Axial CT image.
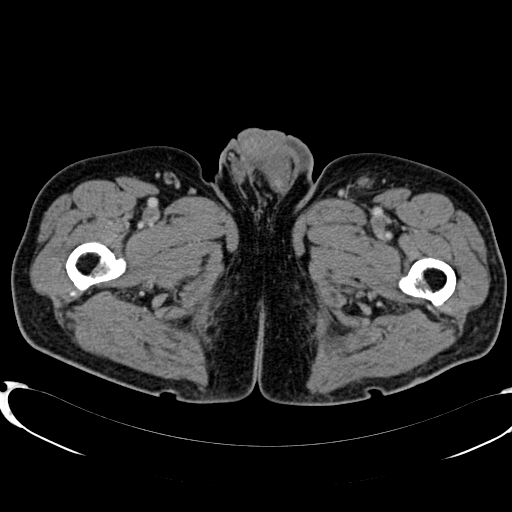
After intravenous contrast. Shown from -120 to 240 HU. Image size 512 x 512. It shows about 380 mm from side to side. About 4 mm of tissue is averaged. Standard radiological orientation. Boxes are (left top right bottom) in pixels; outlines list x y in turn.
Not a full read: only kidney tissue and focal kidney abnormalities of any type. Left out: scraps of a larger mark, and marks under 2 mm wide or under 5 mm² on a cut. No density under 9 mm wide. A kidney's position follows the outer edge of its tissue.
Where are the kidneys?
No kidney is on this slice, which lies about 23 cm below the level of the kidney.
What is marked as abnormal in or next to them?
None.